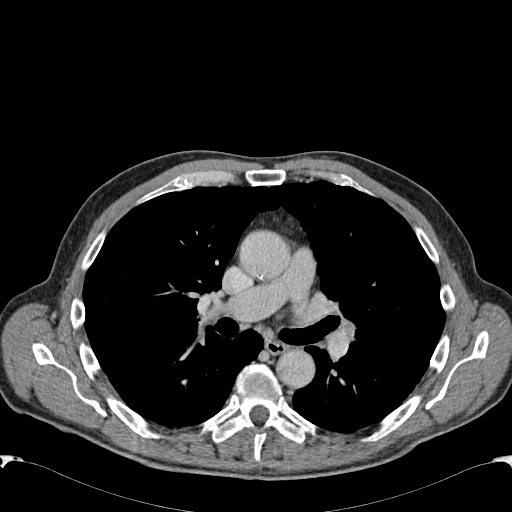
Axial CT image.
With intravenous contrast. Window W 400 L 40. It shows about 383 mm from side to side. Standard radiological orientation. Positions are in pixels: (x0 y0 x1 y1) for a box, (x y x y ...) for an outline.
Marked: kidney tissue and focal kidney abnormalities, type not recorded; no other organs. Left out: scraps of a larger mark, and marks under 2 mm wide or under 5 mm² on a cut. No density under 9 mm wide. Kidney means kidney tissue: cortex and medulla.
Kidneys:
No kidney is on this slice, which lies about 14 cm above the level of the kidneys.